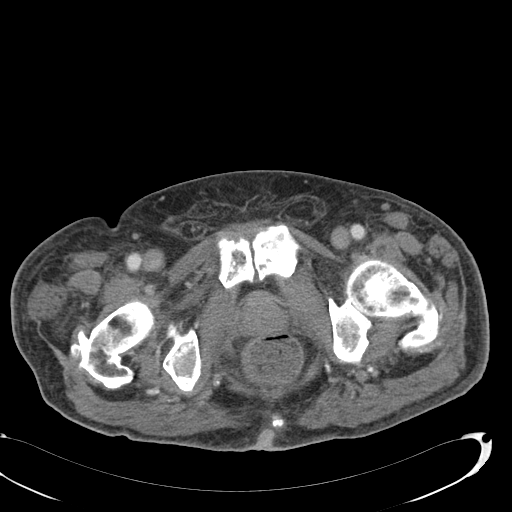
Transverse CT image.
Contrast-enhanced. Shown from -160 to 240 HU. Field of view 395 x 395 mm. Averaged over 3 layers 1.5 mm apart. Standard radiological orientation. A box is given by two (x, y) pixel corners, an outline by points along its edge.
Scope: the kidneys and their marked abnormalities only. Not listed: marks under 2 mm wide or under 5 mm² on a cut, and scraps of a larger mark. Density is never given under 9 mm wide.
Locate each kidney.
The slice lies below the level of the kidneys, by about 15 cm; no kidney tissue is cut.
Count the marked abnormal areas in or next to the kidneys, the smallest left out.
None.